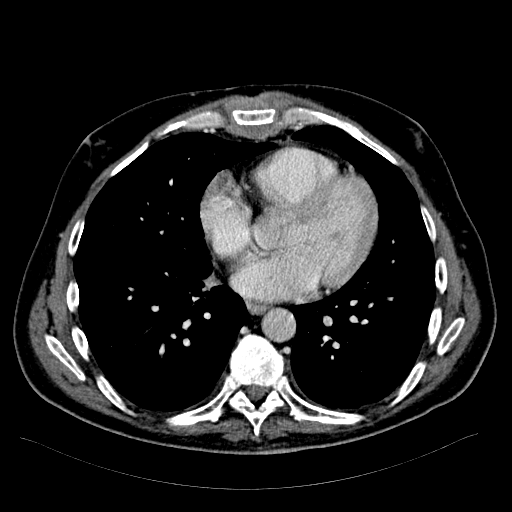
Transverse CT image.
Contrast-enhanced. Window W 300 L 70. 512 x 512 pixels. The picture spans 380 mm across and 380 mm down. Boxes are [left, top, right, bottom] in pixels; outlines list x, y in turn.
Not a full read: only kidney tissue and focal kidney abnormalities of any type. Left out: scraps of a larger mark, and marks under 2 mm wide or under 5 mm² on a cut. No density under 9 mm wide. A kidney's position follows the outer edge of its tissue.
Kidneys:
The slice lies above the level of the kidneys, by about 10 cm; no kidney tissue is cut.